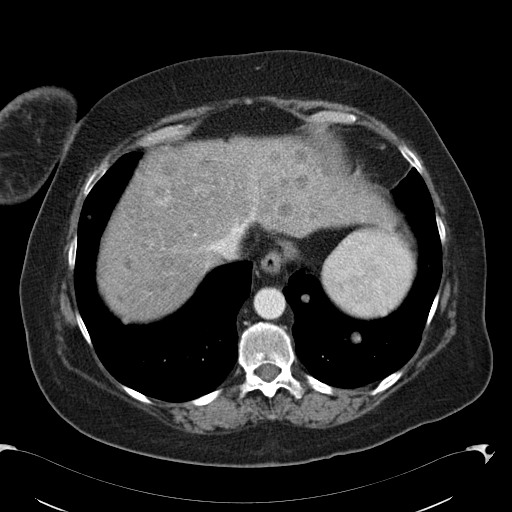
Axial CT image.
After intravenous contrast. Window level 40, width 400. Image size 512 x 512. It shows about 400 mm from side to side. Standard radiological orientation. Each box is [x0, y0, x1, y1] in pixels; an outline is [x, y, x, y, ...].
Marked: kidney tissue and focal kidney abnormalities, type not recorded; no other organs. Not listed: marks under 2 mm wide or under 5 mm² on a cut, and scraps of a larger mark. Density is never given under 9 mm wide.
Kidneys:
The slice lies above the level of the kidneys, by roughly 3 cm; no kidney tissue is cut.